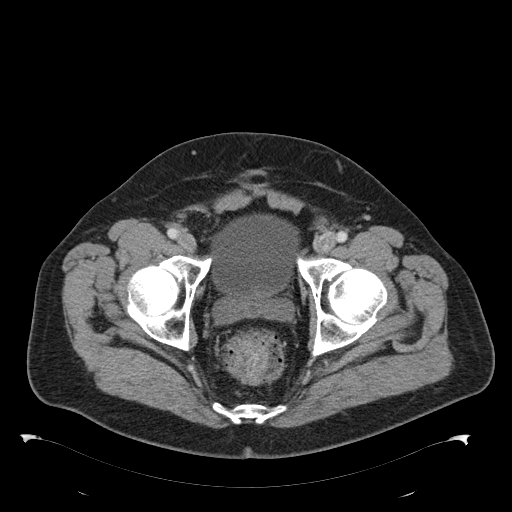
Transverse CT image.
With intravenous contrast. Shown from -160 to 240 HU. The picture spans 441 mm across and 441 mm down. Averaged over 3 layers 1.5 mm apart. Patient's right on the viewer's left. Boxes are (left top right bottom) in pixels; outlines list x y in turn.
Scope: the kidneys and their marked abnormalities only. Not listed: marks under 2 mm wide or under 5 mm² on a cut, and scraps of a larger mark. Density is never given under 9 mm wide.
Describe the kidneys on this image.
No kidney is on this slice, which lies about 17 cm below the level of the kidneys.